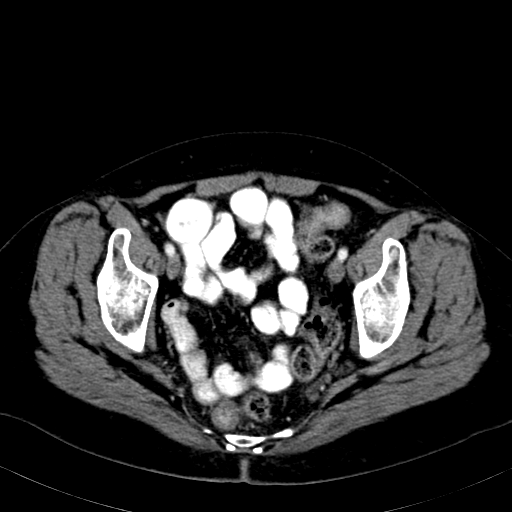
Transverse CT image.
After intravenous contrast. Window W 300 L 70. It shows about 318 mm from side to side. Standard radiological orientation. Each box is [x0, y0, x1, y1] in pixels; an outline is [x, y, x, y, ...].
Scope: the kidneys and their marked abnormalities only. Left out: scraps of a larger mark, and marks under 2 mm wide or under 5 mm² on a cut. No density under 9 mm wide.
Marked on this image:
The slice lies below the level of the kidneys, by about 15 cm; no kidney tissue is cut.